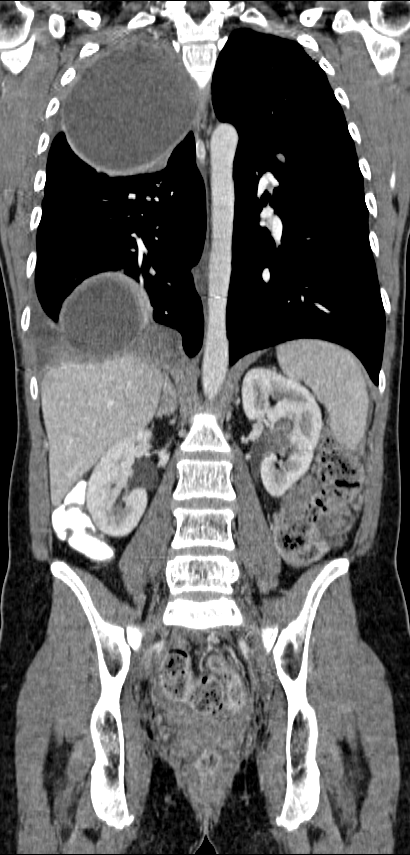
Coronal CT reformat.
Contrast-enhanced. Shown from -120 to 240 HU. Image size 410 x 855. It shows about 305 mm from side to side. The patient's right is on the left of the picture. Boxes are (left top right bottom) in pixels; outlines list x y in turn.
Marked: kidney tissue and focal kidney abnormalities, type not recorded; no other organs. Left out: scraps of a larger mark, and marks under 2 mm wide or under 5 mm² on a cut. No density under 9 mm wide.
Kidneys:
Right kidney tissue: outline (142 431 151 432 149 435 151 439 147 441 139 441 133 445 140 455 136 457 132 465 133 472 129 475 125 484 113 484 111 486 113 488 120 490 121 494 128 494 136 490 144 490 147 494 145 512 139 519 135 528 130 534 122 538 113 538 102 532 96 526 95 521 88 508 87 492 90 485 90 476 94 473 98 464 105 454 113 448 112 446 118 445 124 439 130 437 139 437). Left kidney tissue: outline (258 367 271 369 274 373 280 373 283 377 291 381 294 381 307 389 317 403 321 413 318 441 314 447 308 470 286 490 287 490 283 496 278 497 272 496 266 490 263 484 262 460 264 458 270 458 275 456 278 458 275 465 276 467 279 470 280 470 283 467 287 458 294 451 281 447 277 442 288 440 289 434 291 433 289 431 291 425 288 421 279 421 275 425 268 423 266 419 264 419 262 421 253 421 247 415 244 409 242 399 242 389 244 384 243 382 244 377 252 369 256 369).
Focal abnormality of the left kidney, 22 mm, at (263 420 292 442); about 50 HU inside, darker than the nearby kidney tissue (about 125 HU). 48 mm focal abnormality of the left kidney, lateral part, outline (311 472 315 472 314 475 315 480 311 481 317 484 325 484 327 486 341 486 340 488 322 488 320 490 316 490 310 495 309 499 310 500 306 505 307 506 306 510 297 512 296 513 297 516 285 516 282 513 282 504 285 497 284 494 287 491 287 488 290 486 297 486 303 478 303 476); attenuation near 50 HU, darker than the nearby kidney tissue (about 150 HU).
No focal abnormality is marked in the right kidney on this image.
Impression: two separate marked areas on this image, the largest 48 mm on the left.